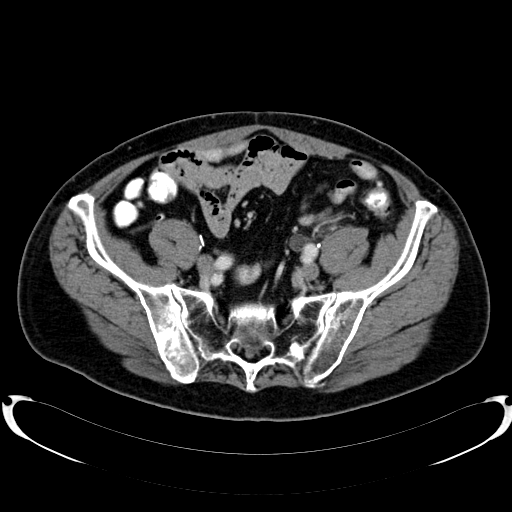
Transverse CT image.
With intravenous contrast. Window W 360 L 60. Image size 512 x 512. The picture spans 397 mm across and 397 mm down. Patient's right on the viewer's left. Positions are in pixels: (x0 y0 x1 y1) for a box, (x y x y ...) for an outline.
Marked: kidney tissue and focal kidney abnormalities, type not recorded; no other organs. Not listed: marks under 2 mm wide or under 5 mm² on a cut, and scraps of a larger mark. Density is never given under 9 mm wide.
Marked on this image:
No kidney is on this slice, which lies roughly 8 cm below the level of the kidneys.